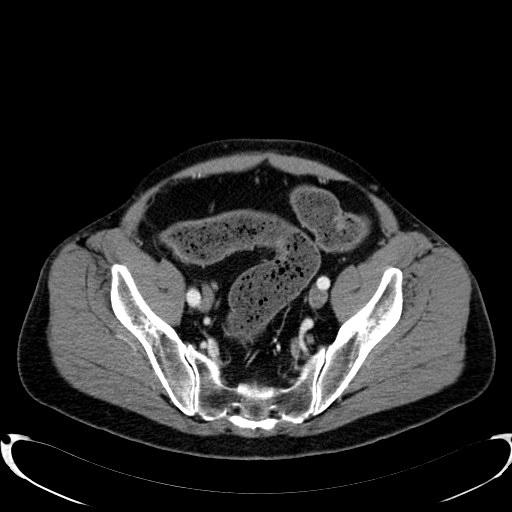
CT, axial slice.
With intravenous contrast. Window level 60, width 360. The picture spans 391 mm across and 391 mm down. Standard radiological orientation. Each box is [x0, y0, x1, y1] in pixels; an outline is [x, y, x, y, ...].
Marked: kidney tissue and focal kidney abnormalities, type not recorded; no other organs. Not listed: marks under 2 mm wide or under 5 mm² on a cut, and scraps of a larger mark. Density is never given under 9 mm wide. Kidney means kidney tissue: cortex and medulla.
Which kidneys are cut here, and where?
The slice lies below the level of the kidney, by roughly 10 cm; no kidney tissue is cut.
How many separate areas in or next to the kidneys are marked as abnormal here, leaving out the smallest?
None.